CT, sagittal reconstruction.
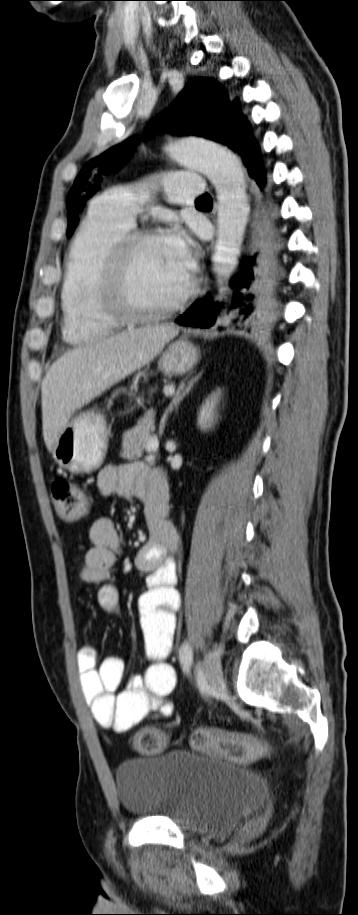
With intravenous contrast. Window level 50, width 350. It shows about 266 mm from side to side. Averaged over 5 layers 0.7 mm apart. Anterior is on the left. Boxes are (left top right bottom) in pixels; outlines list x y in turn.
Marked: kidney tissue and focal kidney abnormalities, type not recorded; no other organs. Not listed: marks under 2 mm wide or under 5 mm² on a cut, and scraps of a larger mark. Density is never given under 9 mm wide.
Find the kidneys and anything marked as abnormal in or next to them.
Left kidney tissue: outline (217 389 222 391 222 397 220 399 219 407 217 409 216 423 211 429 200 429 197 425 197 416 199 414 200 408 204 401).
No focal abnormality is marked in the left kidney on this image.